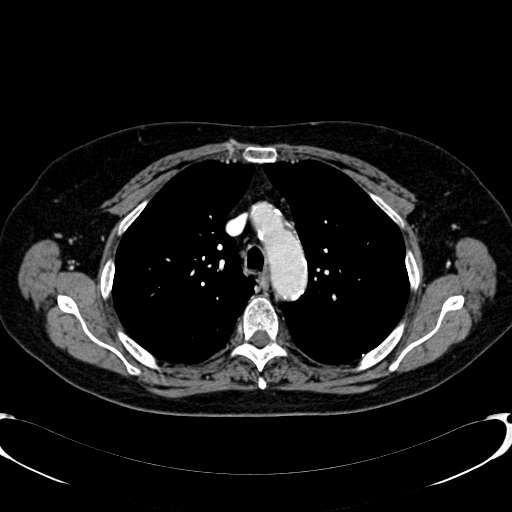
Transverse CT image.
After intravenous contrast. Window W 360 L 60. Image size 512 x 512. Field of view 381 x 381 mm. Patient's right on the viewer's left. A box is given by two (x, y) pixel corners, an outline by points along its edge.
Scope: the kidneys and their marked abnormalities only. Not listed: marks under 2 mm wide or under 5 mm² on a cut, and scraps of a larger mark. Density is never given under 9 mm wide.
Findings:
No kidney is on this slice, which lies roughly 19 cm above the level of the kidney.